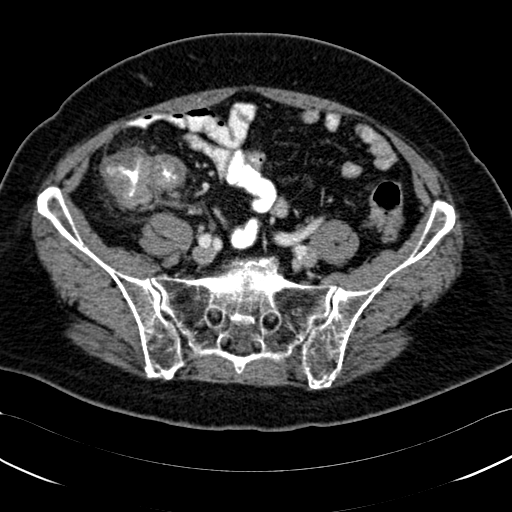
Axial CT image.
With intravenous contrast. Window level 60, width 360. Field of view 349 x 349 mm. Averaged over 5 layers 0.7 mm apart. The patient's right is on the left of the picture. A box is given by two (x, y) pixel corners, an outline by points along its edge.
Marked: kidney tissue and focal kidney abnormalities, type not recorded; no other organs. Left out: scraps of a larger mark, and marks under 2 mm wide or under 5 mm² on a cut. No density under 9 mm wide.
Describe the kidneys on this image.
No kidney is on this slice, which lies roughly 6 cm below the level of the kidneys.